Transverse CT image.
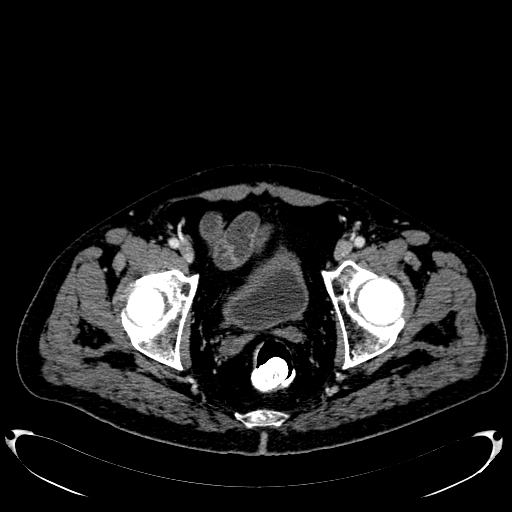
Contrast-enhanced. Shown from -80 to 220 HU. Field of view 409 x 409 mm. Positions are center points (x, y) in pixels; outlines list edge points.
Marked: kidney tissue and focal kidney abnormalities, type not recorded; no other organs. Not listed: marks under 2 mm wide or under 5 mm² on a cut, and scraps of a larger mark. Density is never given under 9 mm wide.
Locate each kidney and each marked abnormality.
No kidney is on this slice, which lies about 16 cm below the level of the kidneys.